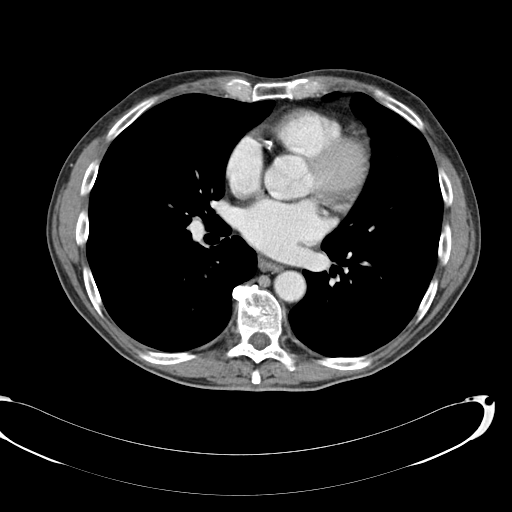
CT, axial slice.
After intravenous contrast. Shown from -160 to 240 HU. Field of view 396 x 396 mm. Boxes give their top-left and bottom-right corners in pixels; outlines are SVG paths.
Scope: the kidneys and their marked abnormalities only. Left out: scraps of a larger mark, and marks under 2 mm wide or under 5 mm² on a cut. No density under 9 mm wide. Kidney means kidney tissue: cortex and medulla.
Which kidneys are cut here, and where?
The slice lies above the level of the kidney, by roughly 10 cm; no kidney tissue is cut.
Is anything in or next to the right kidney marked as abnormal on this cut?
No.
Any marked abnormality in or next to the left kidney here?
No.